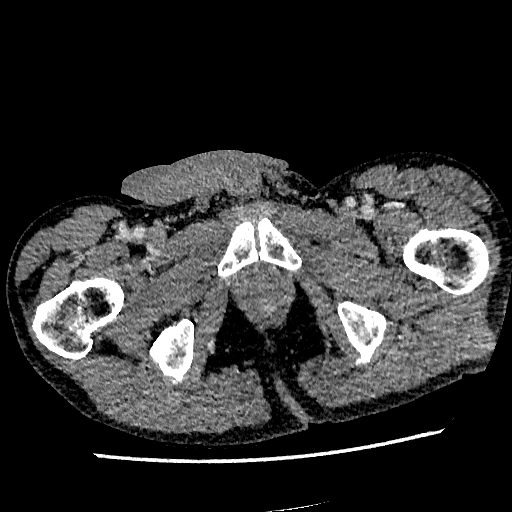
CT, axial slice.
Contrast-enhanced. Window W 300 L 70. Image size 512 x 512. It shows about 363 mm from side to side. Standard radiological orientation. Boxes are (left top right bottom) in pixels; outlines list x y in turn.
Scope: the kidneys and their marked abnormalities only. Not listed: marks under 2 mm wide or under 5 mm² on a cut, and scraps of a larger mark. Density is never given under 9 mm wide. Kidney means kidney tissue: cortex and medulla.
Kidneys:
No kidney is on this slice, which lies about 18 cm below the level of the kidneys.